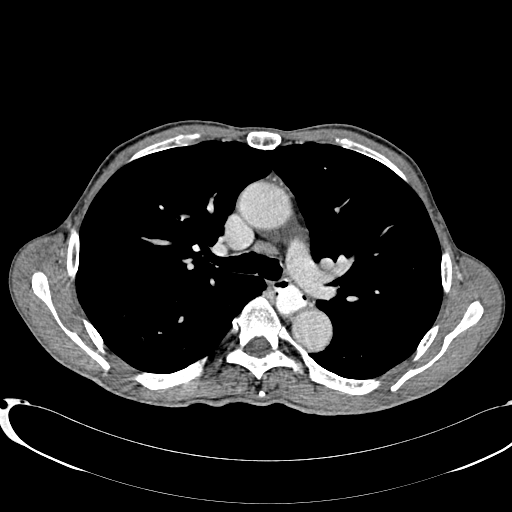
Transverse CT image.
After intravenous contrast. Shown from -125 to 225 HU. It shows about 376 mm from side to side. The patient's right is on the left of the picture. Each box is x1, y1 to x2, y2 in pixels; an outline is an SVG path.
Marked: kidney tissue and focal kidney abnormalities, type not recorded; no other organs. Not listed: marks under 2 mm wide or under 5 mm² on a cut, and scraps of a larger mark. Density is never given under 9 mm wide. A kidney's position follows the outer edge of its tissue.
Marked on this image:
The slice lies above the level of the kidneys, by about 15 cm; no kidney tissue is cut.